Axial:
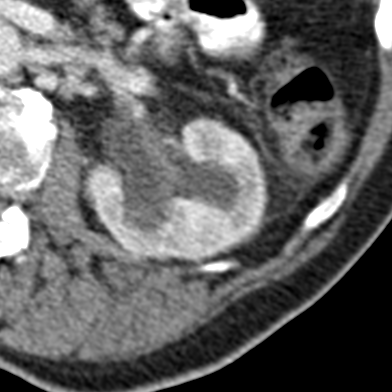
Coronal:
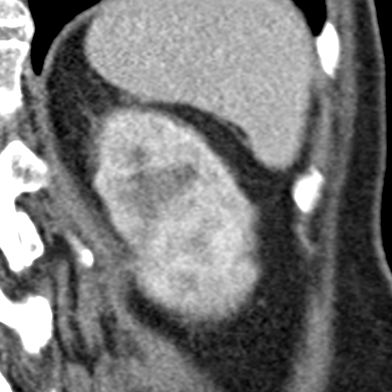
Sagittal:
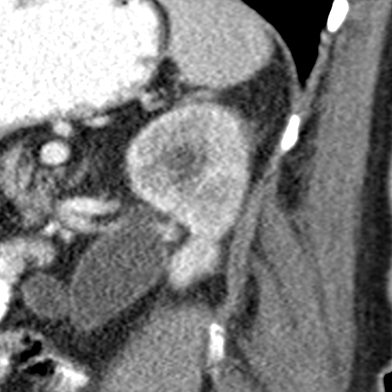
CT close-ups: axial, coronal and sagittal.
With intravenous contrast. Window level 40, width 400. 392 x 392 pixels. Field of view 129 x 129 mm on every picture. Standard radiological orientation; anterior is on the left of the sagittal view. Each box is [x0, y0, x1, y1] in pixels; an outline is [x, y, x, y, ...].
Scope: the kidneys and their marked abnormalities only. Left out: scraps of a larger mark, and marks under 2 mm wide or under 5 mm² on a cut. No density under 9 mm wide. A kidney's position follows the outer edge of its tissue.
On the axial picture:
Left kidney tissue: outline [198, 119, 221, 122, 222, 125, 239, 134, 249, 146, 255, 150, 258, 162, 262, 165, 266, 188, 266, 204, 262, 224, 250, 238, 242, 241, 239, 245, 229, 247, 227, 251, 216, 253, 208, 260, 182, 260, 175, 259, 172, 256, 169, 259, 158, 259, 155, 256, 133, 254, 122, 245, 118, 244, 114, 236, 96, 216, 91, 199, 91, 191, 87, 188, 87, 181, 91, 177, 91, 173, 95, 167, 103, 164, 113, 166, 121, 174, 124, 194, 127, 196, 129, 203, 134, 208, 145, 207, 151, 209, 156, 215, 160, 215, 168, 204, 179, 199, 197, 198, 212, 202, 224, 201, 230, 193, 231, 184, 229, 180, 215, 168, 192, 163, 184, 150, 182, 140, 183, 129, 190, 121], at the level of its mid portion.
No focal abnormality is marked in the left kidney on this image.
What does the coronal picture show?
Left kidney tissue: outline [120, 109, 156, 111, 175, 123, 196, 132, 224, 163, 234, 178, 238, 188, 249, 202, 255, 217, 255, 242, 251, 256, 256, 266, 257, 275, 254, 283, 242, 299, 225, 312, 193, 313, 186, 309, 165, 304, 150, 294, 144, 286, 139, 274, 138, 258, 114, 226, 106, 205, 97, 190, 97, 168, 103, 134, 114, 113].
The left kidney shows no marked lesion here.
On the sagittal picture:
Left kidney tissue: outline [183, 103, 223, 107, 233, 113, 248, 150, 248, 187, 245, 200, 232, 228, 226, 234, 220, 245, 220, 254, 216, 264, 208, 272, 188, 285, 175, 287, 171, 284, 167, 276, 167, 265, 174, 252, 187, 240, 188, 233, 180, 224, 152, 208, 136, 196, 127, 176, 126, 157, 128, 148, 137, 133, 153, 118].
No focal abnormality is marked in the left kidney on this image.